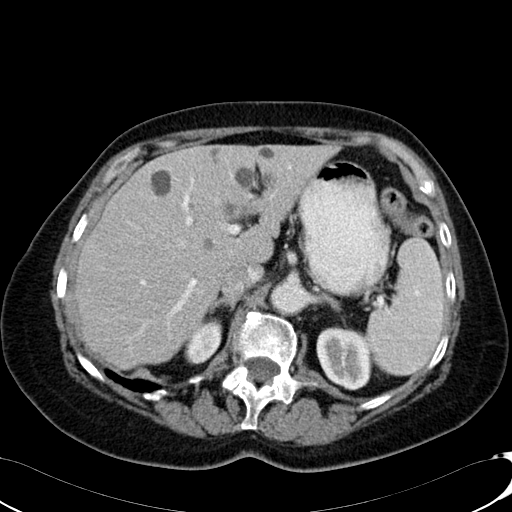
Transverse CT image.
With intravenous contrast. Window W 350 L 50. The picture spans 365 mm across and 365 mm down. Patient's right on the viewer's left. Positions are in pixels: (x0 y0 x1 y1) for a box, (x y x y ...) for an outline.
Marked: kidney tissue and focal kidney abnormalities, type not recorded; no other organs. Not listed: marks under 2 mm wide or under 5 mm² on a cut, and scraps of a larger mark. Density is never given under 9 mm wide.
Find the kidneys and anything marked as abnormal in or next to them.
Right kidney (185 321 222 365), at the level of its upper pole. The left renal parenchyma is at (315 326 372 392), cut through its upper pole.
No focal abnormality is recorded in either kidney on this cut.